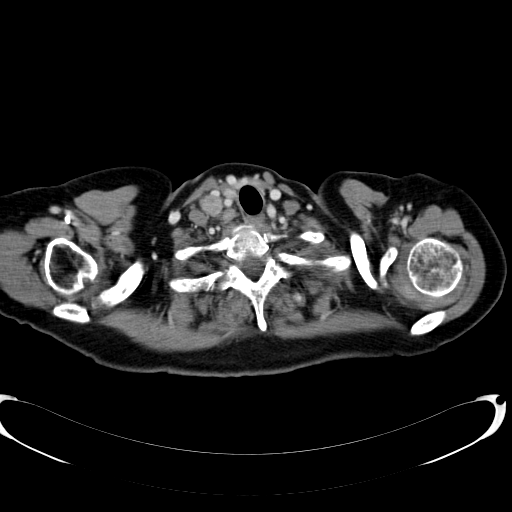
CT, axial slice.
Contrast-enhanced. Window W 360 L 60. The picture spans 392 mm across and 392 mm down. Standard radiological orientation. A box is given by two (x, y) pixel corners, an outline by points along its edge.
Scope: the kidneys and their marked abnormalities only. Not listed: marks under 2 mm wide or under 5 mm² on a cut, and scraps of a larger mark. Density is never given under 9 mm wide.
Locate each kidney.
This slice is about 26 cm above the level of the kidneys and shows no kidney.
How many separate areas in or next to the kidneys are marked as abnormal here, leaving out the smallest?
None.